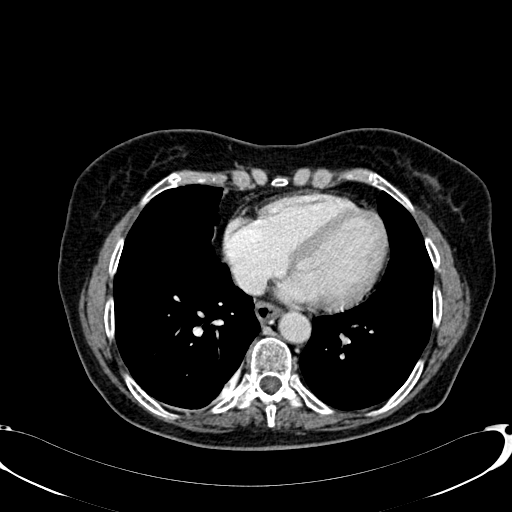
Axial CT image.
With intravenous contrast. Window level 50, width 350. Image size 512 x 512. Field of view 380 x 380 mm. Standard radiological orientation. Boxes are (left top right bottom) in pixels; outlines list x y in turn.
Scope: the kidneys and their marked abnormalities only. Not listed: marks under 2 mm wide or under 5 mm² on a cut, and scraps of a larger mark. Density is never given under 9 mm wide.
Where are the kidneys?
The slice lies above the level of the kidneys, by roughly 8 cm; no kidney tissue is cut.
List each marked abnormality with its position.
None.